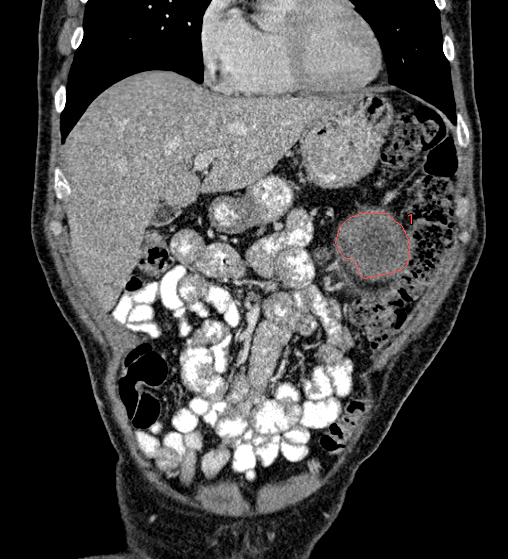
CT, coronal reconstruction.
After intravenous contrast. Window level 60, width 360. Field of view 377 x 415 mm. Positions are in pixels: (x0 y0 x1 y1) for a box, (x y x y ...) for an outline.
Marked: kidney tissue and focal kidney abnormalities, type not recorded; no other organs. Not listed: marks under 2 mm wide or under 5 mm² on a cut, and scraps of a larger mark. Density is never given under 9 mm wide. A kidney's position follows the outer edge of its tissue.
The right kidney is not seen on this cut. Left kidney tissue: outline (338 245 341 252 344 255 354 259 358 263 361 274 365 277 366 277 368 275 375 275 388 271 396 270 404 266 405 267 401 276 392 283 365 283 355 279 348 274 336 260 335 258).
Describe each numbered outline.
1. Focal abnormality of the left kidney, 55 x 48 mm, attenuation near 40 HU.